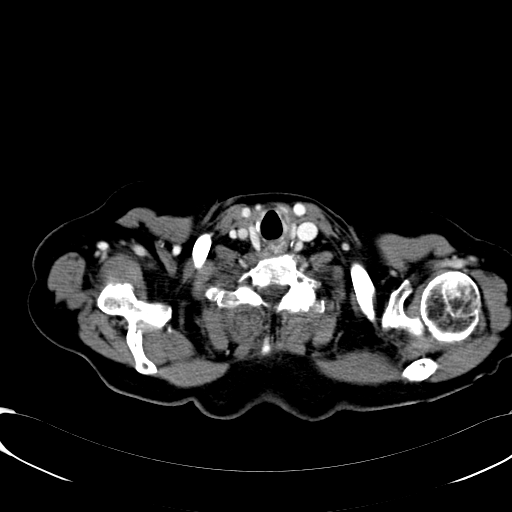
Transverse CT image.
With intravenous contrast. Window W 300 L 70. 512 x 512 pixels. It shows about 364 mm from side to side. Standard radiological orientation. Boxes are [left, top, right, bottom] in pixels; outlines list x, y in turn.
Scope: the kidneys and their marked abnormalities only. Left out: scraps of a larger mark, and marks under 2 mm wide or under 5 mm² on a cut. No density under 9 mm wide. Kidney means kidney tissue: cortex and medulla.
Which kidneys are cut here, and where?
This slice is roughly 29 cm above the level of the kidneys and shows no kidney.
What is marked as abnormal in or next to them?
None.